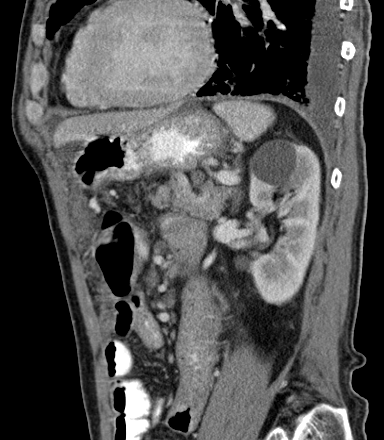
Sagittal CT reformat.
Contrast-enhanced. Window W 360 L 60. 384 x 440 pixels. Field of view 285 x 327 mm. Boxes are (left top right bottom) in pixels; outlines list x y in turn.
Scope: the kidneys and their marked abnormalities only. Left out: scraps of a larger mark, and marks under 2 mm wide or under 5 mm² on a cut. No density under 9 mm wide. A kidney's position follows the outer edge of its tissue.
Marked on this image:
Left kidney tissue: outline (293 143 311 149 316 153 318 158 320 170 322 173 319 221 313 255 299 290 295 296 288 302 276 304 268 303 261 297 249 270 251 262 256 258 272 251 281 237 285 234 286 231 284 226 284 219 286 217 284 216 280 216 279 213 275 210 270 212 258 211 256 207 250 202 250 197 248 195 249 174 256 176 260 181 273 186 281 186 286 184 292 178 293 172 296 168 297 154).
- Focal lesion of the left kidney, at (234 255 250 272); seen only at its margin on this cut.
- Focal lesion of the left kidney, anterior upper pole, 3.8 x 3.4 cm, outline (272 139 288 140 295 147 297 152 297 167 293 173 292 179 286 185 282 186 272 186 264 182 261 182 250 173 250 159 253 154 263 144); average density 5 HU, close to water in density.